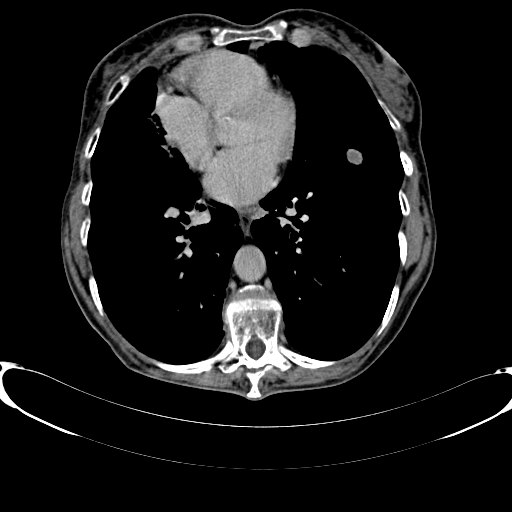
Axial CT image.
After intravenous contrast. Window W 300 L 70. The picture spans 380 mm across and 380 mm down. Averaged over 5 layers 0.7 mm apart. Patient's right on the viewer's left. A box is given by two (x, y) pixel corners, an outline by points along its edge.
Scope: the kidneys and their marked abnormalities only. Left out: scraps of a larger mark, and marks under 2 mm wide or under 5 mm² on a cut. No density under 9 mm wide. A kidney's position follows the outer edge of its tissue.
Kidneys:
The slice lies above the level of the kidneys, by roughly 6 cm; no kidney tissue is cut.